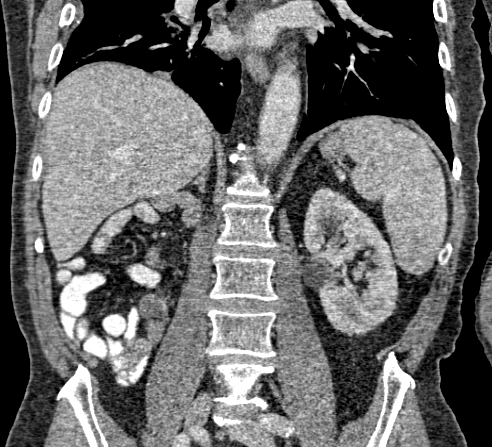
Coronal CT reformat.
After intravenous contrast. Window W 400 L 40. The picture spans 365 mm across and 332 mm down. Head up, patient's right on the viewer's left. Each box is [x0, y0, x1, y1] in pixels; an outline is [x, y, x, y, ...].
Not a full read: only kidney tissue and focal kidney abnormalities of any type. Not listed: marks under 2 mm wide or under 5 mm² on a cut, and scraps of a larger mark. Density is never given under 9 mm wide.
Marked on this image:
No right kidney on this image. Left kidney tissue: outline [320, 190, 330, 190, 345, 196, 349, 201, 365, 214, 372, 221, 377, 230, 382, 235, 392, 254, 398, 281, 398, 299, 396, 302, 396, 307, 394, 312, 388, 319, 363, 336, 350, 336, 336, 329, 326, 315, 321, 303, 321, 298, 315, 290, 322, 288, 326, 284, 329, 284, 333, 278, 329, 267, 324, 259, 320, 257, 311, 257, 310, 252, 306, 248, 305, 220, 312, 197, 316, 192].
| Finding | Site and notes | Size | Density | Location |
|---|---|---|---|---|
| abnormality, left kidney | medial mid portion | 26 x 24 mm | mean about -10 HU, hypodense to the adjacent parenchyma (100 HU) | [298, 256, 334, 290] |